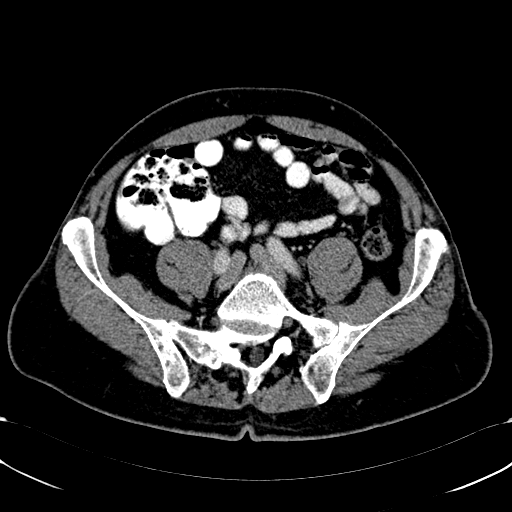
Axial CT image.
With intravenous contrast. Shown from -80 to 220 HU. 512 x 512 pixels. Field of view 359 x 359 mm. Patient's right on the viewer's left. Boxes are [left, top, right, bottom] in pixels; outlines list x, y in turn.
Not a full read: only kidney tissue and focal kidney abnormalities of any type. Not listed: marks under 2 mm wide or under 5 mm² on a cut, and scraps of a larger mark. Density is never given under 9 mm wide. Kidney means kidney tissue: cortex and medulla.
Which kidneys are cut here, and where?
No kidney is on this slice, which lies roughly 5 cm below the level of the kidneys.
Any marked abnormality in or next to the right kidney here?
No.
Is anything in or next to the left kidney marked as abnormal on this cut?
No.